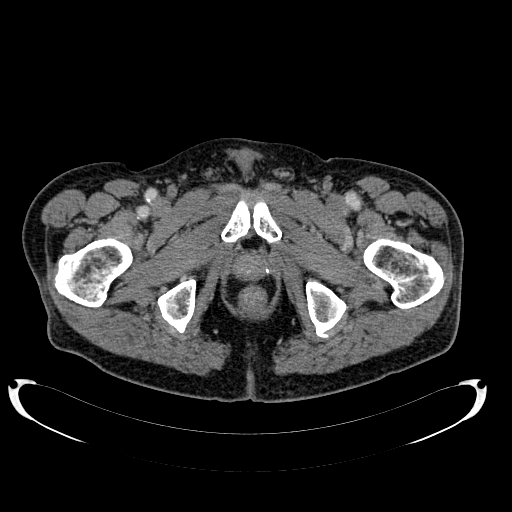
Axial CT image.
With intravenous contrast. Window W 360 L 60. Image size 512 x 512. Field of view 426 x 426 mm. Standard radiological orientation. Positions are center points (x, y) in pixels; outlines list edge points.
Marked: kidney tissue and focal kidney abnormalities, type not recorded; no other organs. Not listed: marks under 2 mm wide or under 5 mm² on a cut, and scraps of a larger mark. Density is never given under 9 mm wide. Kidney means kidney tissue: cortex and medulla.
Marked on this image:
No kidney is on this slice, which lies about 20 cm below the level of the kidneys.